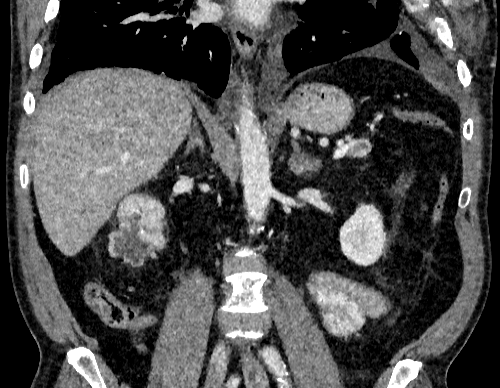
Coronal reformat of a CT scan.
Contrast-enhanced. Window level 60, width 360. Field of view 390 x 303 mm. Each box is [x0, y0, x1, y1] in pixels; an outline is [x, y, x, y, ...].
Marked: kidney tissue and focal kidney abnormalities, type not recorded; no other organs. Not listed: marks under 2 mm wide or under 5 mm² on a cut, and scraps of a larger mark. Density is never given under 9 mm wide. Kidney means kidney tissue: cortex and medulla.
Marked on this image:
Right kidney tissue: outline [131, 196, 142, 196, 148, 200, 155, 200, 159, 202, 163, 208, 161, 226, 161, 235, 163, 238, 163, 243, 155, 254, 147, 256, 144, 258, 143, 255, 146, 254, 148, 246, 141, 243, 137, 237, 137, 232, 140, 229, 138, 227, 140, 217, 135, 214, 128, 218, 128, 221, 131, 225, 131, 231, 126, 231, 114, 238, 115, 255, 109, 250, 111, 245, 111, 234, 118, 224, 119, 207, 121, 203]. Left kidney tissue: outline [360, 205, 374, 206, 380, 212, 381, 217, 383, 219, 386, 238, 386, 246, 384, 252, 371, 266, 368, 267, 358, 266, 345, 257, 342, 252, 339, 239, 340, 229, 348, 218, 356, 211, 357, 207].
Abnormality of the right kidney, lateral part, 40 by 26 mm, outline [133, 214, 140, 215, 140, 220, 138, 224, 138, 226, 140, 230, 137, 233, 137, 236, 145, 245, 148, 245, 146, 255, 143, 256, 140, 266, 134, 266, 126, 257, 115, 257, 114, 250, 115, 244, 114, 237, 118, 236, 125, 231, 129, 231, 131, 230, 130, 229, 131, 226, 128, 222, 128, 217, 130, 217]; attenuation near 25 HU, hypodense to the adjacent parenchyma (115 HU).
The left kidney shows no marked abnormality here.